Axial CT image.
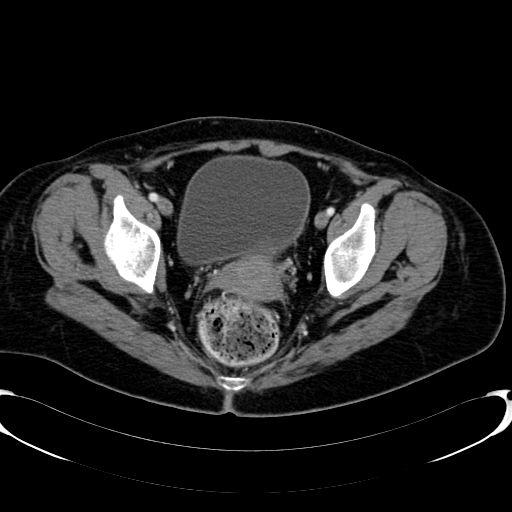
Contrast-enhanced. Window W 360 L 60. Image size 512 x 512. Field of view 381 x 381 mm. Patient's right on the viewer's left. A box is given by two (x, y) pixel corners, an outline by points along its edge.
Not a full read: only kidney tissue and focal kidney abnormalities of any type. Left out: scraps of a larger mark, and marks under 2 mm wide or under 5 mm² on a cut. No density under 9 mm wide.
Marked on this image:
No kidney is on this slice, which lies roughly 13 cm below the level of the kidneys.